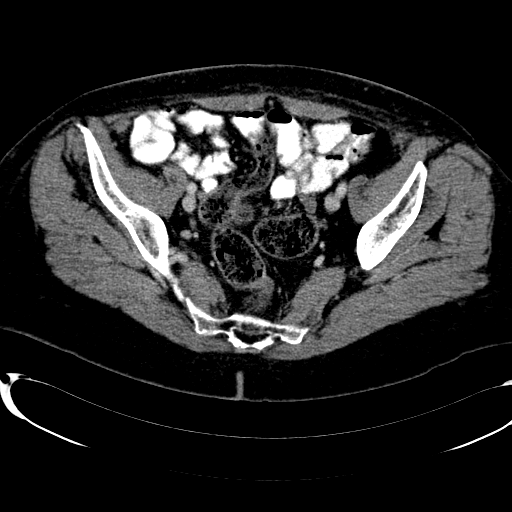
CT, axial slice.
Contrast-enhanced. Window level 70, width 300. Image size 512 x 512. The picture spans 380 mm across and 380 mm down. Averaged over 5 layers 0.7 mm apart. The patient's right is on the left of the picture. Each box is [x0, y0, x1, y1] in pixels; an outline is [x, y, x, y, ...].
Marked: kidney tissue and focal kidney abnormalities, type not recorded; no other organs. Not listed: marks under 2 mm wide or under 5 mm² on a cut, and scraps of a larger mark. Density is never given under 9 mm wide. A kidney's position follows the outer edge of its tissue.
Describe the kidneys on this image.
This slice is roughly 8 cm below the level of the kidneys and shows no kidney.